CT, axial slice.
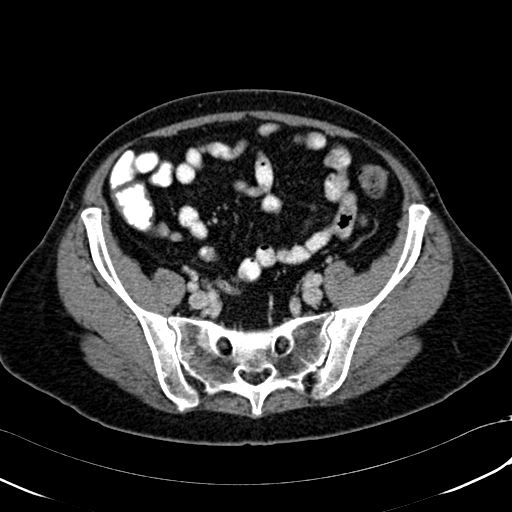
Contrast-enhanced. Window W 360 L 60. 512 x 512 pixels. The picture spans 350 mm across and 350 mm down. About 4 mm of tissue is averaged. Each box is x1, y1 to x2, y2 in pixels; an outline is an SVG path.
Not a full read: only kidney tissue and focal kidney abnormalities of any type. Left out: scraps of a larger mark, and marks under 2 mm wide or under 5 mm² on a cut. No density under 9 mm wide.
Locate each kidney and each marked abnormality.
This slice is about 7 cm below the level of the kidneys and shows no kidney.